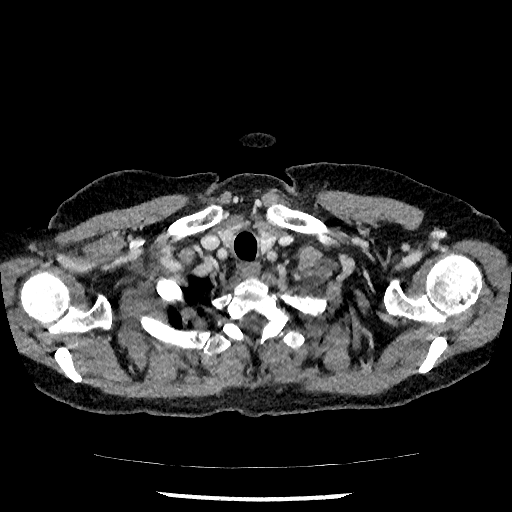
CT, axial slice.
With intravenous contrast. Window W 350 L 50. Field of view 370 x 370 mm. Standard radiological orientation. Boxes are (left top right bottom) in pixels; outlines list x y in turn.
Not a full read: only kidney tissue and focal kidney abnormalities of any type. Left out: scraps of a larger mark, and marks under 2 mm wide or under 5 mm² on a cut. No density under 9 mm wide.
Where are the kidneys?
The slice lies above the level of the kidneys, by about 26 cm; no kidney tissue is cut.
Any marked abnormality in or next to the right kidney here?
No.
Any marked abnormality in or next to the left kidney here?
No.